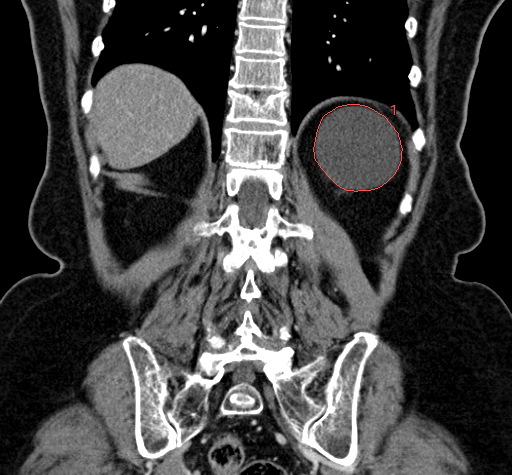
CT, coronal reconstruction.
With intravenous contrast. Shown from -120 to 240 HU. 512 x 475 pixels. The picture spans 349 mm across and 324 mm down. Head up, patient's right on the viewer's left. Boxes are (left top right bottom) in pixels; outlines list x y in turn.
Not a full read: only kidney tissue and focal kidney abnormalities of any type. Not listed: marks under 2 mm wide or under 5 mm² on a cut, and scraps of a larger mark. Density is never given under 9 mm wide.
No right kidney on this image. No left kidney tissue is outlined on this cut, only the focal lesion.
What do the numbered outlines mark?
1. Focal lesion of the left kidney, 61 x 55 mm, mean about 5 HU, close to water in density.